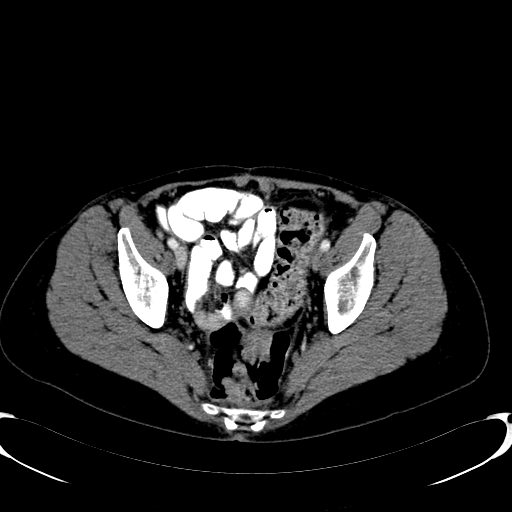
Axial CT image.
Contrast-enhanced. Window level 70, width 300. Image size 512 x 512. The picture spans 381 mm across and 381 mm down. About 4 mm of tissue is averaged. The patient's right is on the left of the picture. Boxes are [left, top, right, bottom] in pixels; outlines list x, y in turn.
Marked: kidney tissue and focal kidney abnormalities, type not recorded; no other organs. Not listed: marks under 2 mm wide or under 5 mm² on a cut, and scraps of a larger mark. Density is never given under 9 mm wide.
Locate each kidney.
No kidney is on this slice, which lies about 14 cm below the level of the kidneys.
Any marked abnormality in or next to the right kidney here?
No.
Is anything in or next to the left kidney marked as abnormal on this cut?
No.